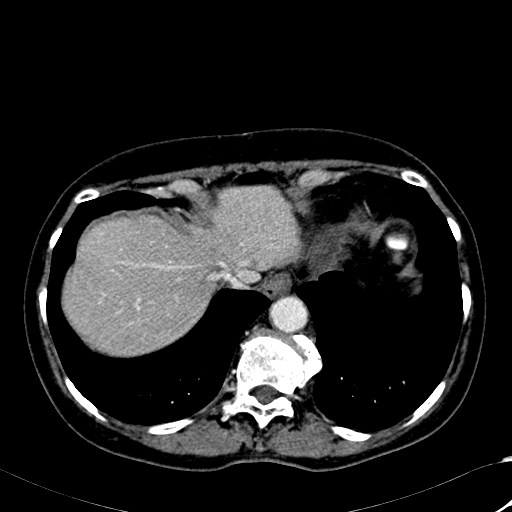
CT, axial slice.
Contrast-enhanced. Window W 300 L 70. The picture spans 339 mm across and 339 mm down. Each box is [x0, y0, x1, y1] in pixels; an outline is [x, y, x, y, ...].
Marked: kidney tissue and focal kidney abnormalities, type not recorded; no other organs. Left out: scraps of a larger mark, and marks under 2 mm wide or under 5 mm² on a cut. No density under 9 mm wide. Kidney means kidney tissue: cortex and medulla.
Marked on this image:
The slice lies above the level of the kidney, by about 3 cm; no kidney tissue is cut.